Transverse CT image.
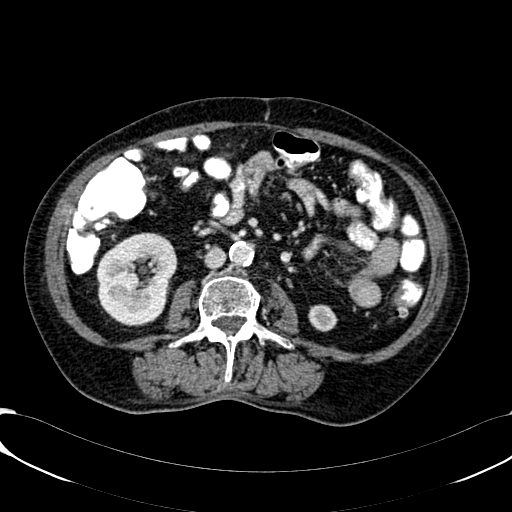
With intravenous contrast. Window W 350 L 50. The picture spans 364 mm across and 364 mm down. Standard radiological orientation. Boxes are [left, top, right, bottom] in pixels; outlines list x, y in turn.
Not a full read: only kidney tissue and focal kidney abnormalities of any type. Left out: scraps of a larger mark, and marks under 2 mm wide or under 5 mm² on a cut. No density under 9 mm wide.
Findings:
The right renal parenchyma is at [95, 231, 178, 326]. Left kidney [307, 303, 339, 333], at the level of its lower pole.
No focal abnormality is recorded in either kidney on this cut.